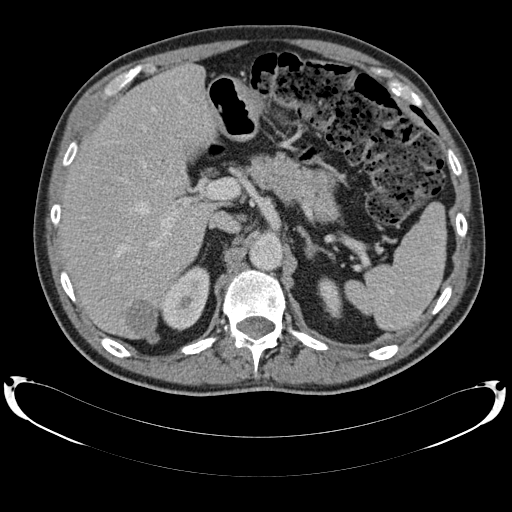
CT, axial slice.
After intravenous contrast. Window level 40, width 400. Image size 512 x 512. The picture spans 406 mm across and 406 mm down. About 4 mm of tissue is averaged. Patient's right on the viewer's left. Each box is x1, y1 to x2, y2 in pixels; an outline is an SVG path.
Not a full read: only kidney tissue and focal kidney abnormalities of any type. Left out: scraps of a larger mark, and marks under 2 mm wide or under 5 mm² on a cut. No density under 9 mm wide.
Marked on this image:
Right kidney tissue: outline M196 268H202L206 270L210 279L209 295L206 307L202 315L194 324L185 330H178L165 322L162 313V302L170 286L188 272Z, at the level of its upper pole. Left kidney tissue: outline M322 278H327L335 282L338 287L341 300L340 314L338 316H335L329 311L324 300L320 296L319 284L320 280Z; the slice crosses its upper pole.
No abnormality is recorded in either kidney on this cut.